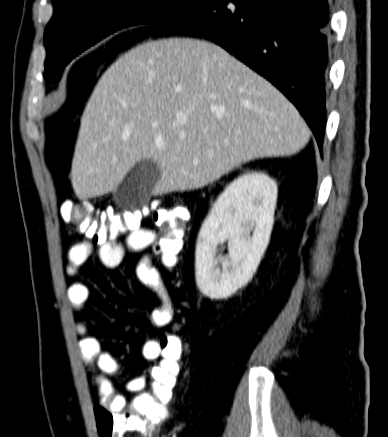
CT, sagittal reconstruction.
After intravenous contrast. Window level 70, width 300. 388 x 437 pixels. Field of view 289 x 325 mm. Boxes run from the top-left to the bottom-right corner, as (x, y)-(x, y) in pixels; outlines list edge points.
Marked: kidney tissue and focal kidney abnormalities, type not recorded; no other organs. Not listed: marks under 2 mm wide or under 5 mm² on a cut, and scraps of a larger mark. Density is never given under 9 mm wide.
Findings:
The right renal parenchyma is at (193, 171)-(279, 302).
No focal abnormality is marked in the right kidney on this image.